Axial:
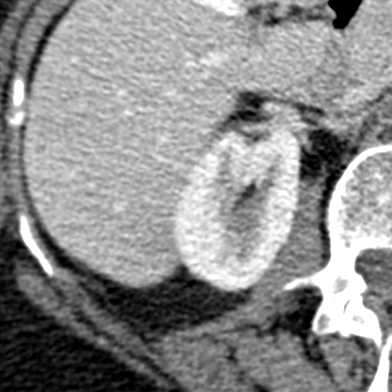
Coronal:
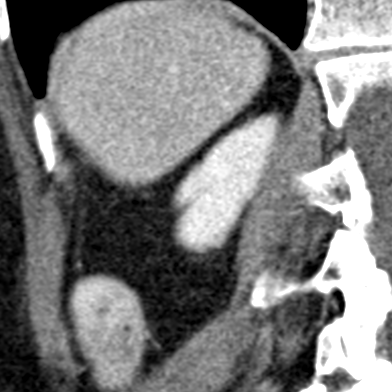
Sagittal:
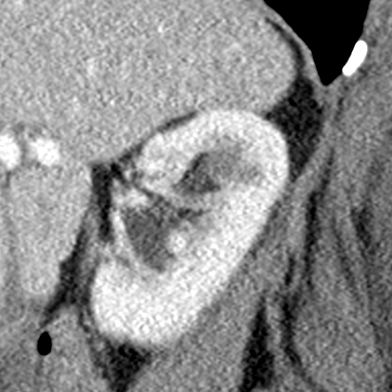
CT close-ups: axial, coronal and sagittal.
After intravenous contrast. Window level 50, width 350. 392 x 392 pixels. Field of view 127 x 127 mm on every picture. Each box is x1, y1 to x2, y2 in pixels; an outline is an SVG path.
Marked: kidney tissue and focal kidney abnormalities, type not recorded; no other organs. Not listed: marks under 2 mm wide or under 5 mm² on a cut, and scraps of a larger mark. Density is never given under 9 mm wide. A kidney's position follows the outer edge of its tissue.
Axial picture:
Right kidney x1=168 y1=116 x2=304 y2=294.
The right kidney shows no marked focal lesion here.
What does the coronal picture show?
Right kidney tissue: x1=171 y1=112 x2=284 y2=259.
No focal lesion is recorded in the right kidney on this cut.
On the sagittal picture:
The right renal parenchyma is at x1=88 y1=104 x2=293 y2=351.
No focal lesion is recorded in the right kidney on this cut.